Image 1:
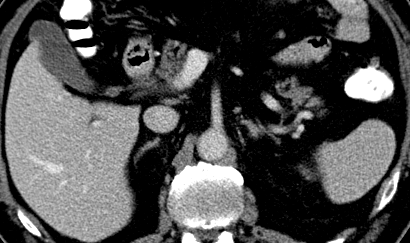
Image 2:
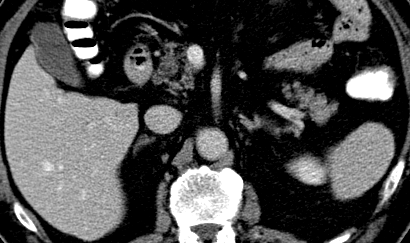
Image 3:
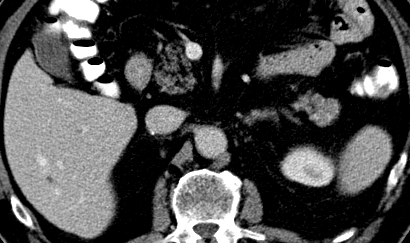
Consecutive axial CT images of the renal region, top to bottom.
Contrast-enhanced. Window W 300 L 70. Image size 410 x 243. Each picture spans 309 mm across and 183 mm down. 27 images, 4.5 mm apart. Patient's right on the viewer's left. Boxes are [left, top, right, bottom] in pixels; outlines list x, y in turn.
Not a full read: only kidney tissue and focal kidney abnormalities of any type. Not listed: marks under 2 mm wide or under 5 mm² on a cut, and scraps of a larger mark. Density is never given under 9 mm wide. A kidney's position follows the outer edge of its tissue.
Left kidney: first seen on image 2. On image 3, left kidney [279, 145, 336, 188]. No focal lesion is marked on images 1 to 3.
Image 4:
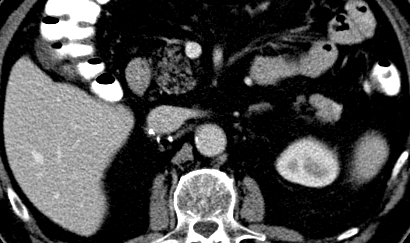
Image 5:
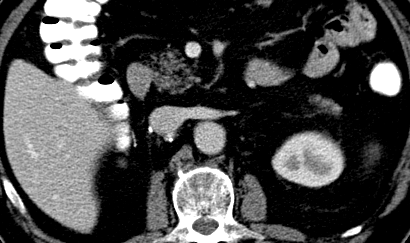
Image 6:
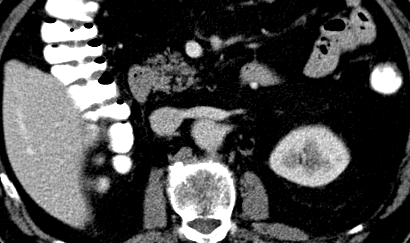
Image 5: left kidney [270, 131, 346, 189]. No focal lesion is marked on images 4 to 6.
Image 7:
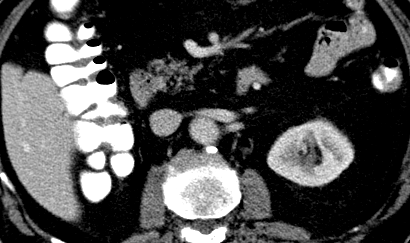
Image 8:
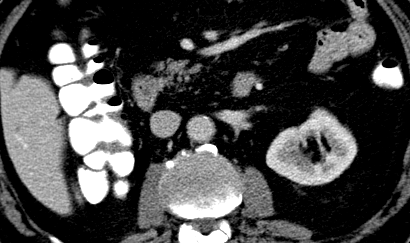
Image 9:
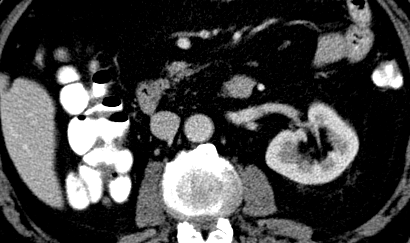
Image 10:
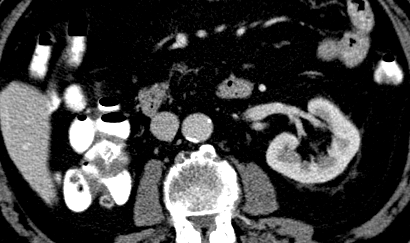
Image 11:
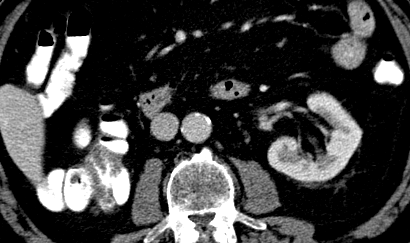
Image 7: left kidney [266, 118, 356, 188]. No focal lesion is marked on images 7 to 11.
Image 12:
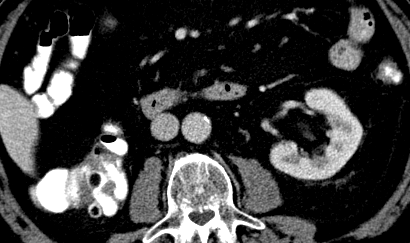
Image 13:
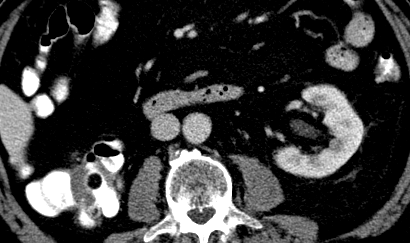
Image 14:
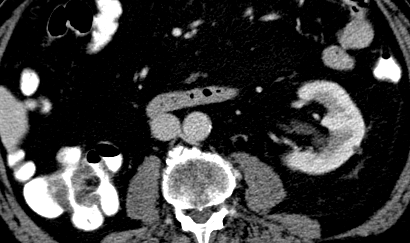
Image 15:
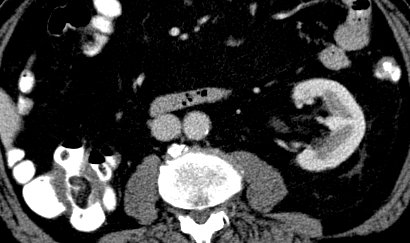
Image 13: left kidney [273, 83, 365, 180]. 1.0 x 0.6 cm focal lesion of the left kidney, posterolateral middle third, seen on image 14, [350, 144, 364, 156].
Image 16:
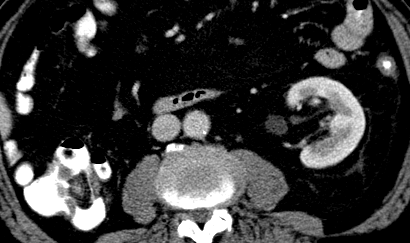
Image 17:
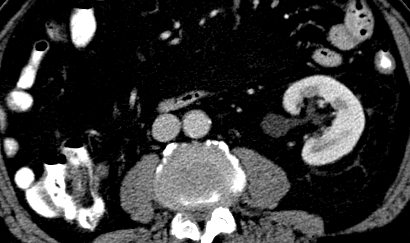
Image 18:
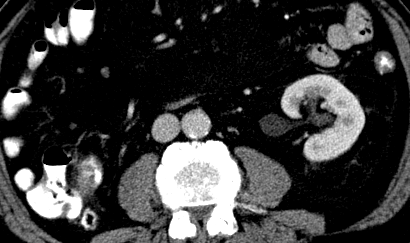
Image 16: left kidney [285, 75, 367, 169]. Images 16 to 18: no focal lesion recorded.
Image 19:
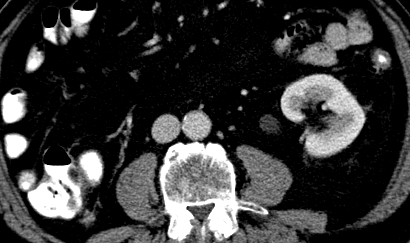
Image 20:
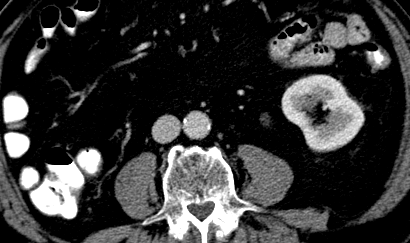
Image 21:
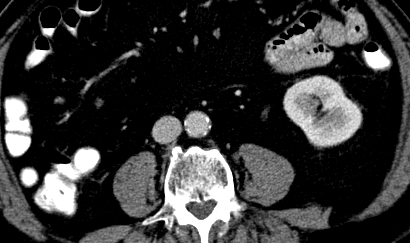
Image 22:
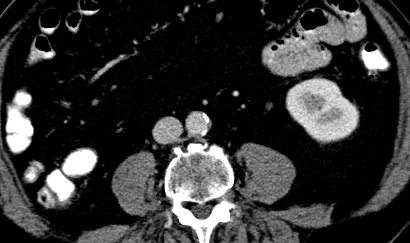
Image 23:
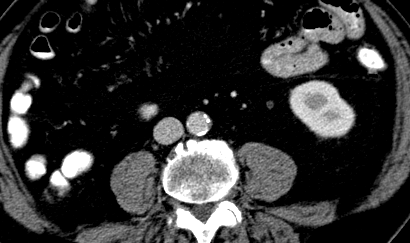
On image 22, left kidney [285, 76, 360, 144]. No focal lesion is marked on images 19 to 23.
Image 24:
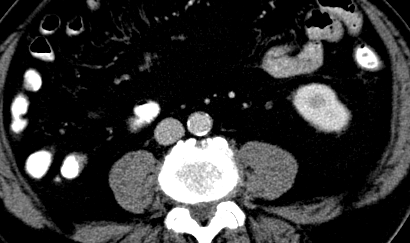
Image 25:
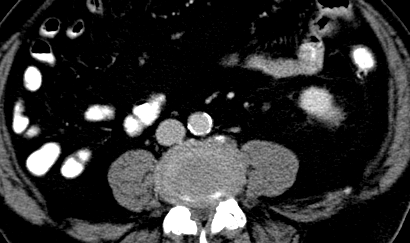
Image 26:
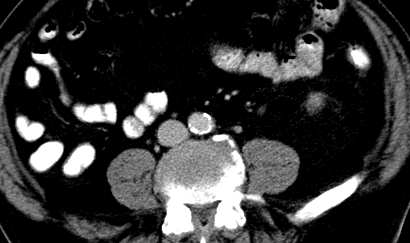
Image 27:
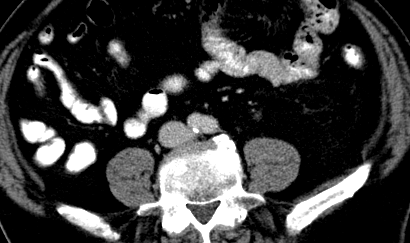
On image 26, left kidney [306, 91, 326, 110]. Images 24 to 27: no focal lesion recorded. Left kidney: last seen on image 26.
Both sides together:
There is no right kidney.
The left kidney measures about 13 cm from pole to pole (tissue volume about 200 mL), with one marked focal lesion.